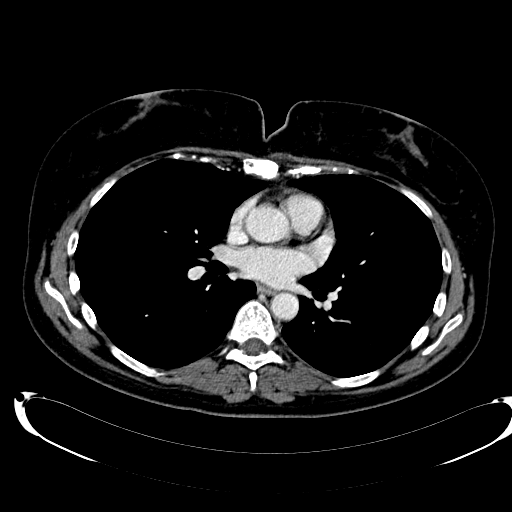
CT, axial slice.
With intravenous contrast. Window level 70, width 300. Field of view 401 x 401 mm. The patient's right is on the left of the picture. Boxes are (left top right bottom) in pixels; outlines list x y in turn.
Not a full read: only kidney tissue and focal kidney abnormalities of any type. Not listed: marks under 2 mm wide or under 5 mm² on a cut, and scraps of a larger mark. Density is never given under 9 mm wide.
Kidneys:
The slice lies above the level of the kidneys, by about 13 cm; no kidney tissue is cut.